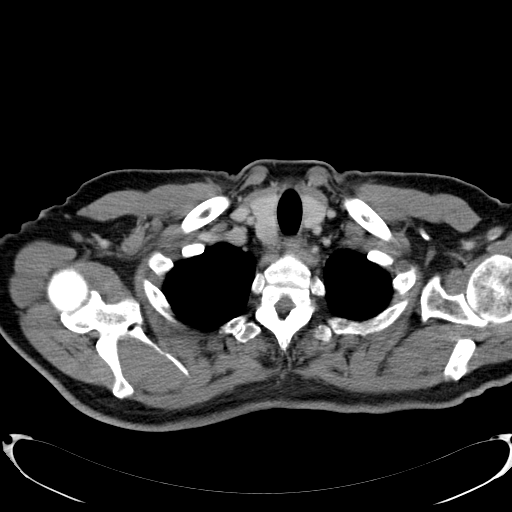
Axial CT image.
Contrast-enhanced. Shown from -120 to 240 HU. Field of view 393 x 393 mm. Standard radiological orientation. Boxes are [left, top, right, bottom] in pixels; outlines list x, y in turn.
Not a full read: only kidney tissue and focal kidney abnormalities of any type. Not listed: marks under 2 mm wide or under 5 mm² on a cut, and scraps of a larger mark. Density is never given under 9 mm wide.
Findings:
No kidney is on this slice, which lies about 28 cm above the level of the kidneys.